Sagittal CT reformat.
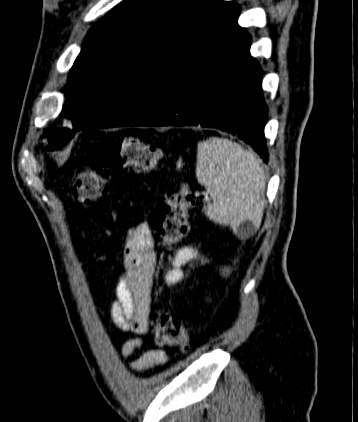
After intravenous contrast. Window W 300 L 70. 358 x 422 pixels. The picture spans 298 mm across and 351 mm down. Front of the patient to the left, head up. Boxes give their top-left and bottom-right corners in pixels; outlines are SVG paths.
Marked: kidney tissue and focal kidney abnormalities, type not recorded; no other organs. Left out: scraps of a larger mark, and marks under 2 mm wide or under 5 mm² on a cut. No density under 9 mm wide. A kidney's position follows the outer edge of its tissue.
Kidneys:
Left kidney tissue: x1=165 y1=247 x2=198 y2=285.
Left renal abnormality, at x1=219 y1=264 x2=233 y2=280; only its edge is cut here.